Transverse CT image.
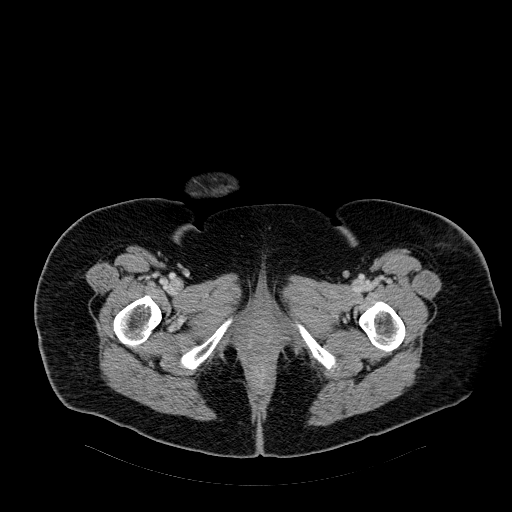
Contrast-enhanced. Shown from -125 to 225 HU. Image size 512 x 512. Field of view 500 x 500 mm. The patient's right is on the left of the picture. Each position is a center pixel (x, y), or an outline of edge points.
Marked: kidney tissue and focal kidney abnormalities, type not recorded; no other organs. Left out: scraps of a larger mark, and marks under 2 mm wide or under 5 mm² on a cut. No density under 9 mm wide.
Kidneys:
This slice is roughly 27 cm below the level of the kidneys and shows no kidney.